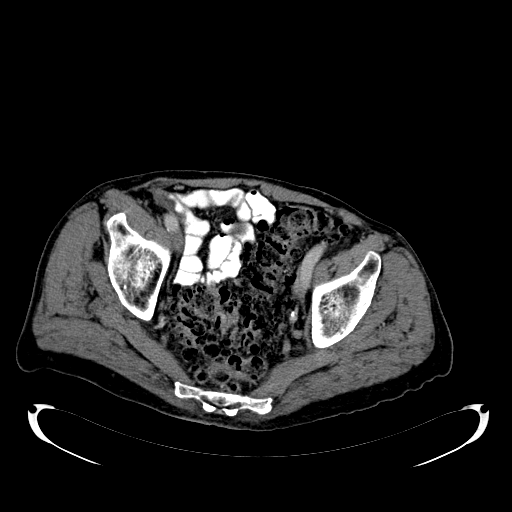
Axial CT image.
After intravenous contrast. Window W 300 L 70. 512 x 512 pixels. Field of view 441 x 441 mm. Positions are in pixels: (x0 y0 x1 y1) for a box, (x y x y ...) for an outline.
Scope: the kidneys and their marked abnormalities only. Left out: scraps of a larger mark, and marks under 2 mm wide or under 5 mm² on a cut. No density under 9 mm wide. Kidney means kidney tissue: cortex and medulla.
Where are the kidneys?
The slice lies below the level of the kidneys, by roughly 9 cm; no kidney tissue is cut.
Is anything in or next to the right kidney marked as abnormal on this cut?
No.
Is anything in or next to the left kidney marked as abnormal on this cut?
No.